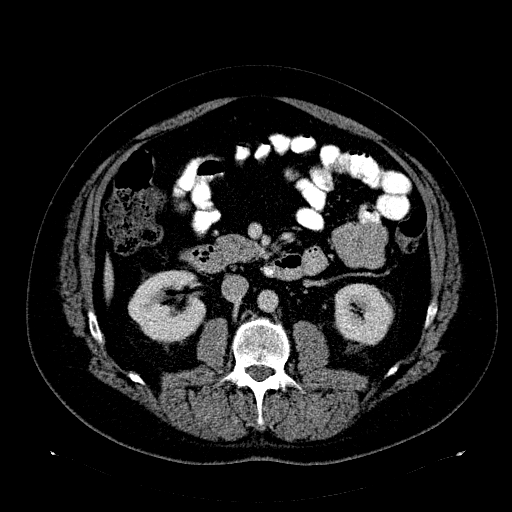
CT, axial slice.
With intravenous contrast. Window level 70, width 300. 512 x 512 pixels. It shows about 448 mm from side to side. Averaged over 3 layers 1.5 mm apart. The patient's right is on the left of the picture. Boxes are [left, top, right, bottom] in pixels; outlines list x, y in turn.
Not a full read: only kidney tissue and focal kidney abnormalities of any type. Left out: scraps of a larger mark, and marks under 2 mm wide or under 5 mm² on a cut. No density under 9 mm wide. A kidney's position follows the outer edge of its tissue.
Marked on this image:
Right kidney tissue: [126, 269, 207, 344], cut through its mid portion. Left kidney [333, 282, 395, 346], cut through its lower pole.
No focal abnormality is marked in either kidney on this image.